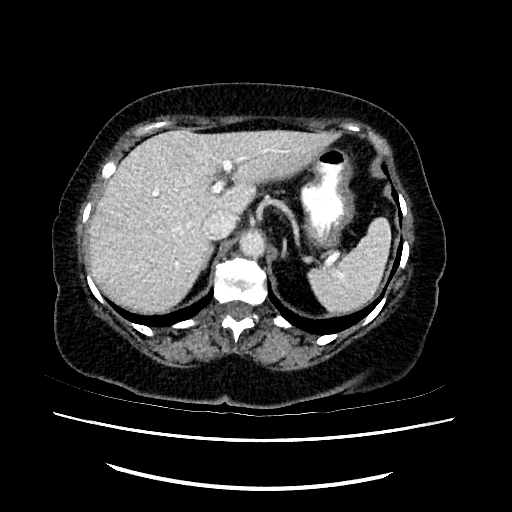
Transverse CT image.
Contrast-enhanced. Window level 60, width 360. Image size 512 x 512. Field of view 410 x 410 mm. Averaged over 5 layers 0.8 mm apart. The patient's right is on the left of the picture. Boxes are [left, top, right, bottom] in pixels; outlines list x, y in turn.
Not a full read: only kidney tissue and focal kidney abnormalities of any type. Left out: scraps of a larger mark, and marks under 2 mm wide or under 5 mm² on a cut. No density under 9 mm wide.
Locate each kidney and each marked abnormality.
This slice is less than 3 cm above the level of the kidneys and shows no kidney.